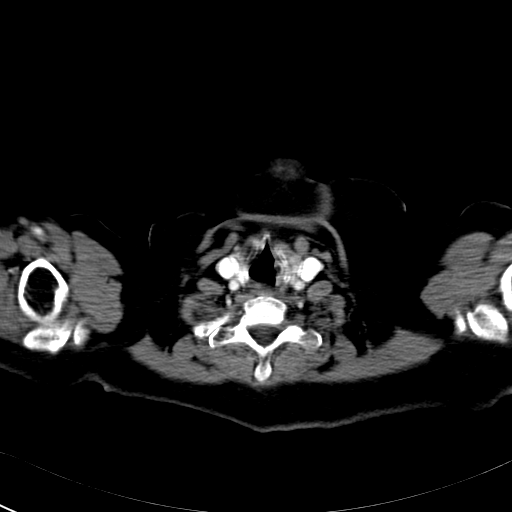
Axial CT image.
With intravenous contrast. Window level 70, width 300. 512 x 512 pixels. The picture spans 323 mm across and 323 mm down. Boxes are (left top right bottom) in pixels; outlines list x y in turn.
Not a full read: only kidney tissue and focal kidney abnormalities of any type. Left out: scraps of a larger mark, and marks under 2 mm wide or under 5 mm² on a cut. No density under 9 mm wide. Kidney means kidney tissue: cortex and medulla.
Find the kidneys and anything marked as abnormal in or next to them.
The slice lies above the level of the kidneys, by about 27 cm; no kidney tissue is cut.